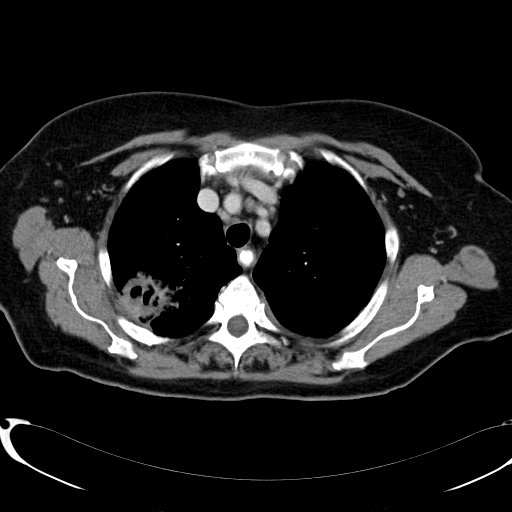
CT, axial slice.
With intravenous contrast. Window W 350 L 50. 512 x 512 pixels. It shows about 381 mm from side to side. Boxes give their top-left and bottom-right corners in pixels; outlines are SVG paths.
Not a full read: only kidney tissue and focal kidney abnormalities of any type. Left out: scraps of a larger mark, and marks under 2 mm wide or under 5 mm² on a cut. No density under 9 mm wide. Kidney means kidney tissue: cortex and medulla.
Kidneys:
The slice lies above the level of the kidneys, by roughly 20 cm; no kidney tissue is cut.